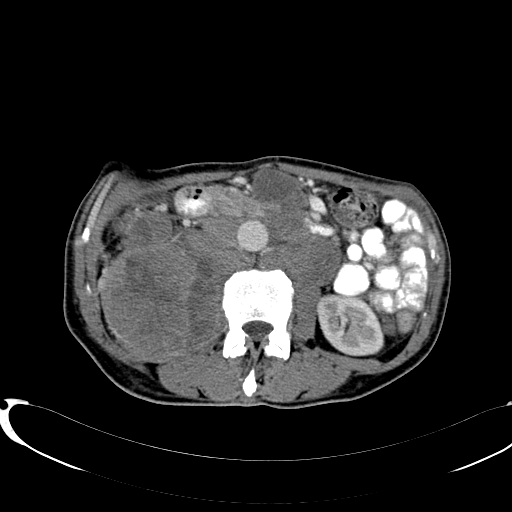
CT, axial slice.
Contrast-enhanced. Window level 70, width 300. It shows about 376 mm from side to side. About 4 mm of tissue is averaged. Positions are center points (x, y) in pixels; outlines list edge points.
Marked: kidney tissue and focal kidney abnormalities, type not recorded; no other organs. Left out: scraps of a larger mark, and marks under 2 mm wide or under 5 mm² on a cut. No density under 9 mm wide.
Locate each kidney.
No right kidney on this image. Left kidney tissue: outline (332, 294) (344, 298) (359, 300) (368, 305) (372, 309) (378, 318) (380, 328) (383, 332) (385, 339) (385, 344) (380, 352) (372, 356) (351, 356) (340, 352) (329, 343) (320, 327) (318, 309) (319, 303) (322, 298) (324, 296), cut through its lower pole.
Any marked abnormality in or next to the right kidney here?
No.
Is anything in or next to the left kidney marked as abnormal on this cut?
No. The left kidney shows no marked focal abnormality here.